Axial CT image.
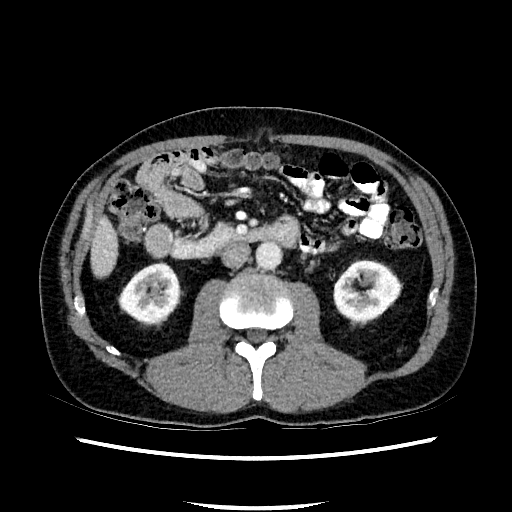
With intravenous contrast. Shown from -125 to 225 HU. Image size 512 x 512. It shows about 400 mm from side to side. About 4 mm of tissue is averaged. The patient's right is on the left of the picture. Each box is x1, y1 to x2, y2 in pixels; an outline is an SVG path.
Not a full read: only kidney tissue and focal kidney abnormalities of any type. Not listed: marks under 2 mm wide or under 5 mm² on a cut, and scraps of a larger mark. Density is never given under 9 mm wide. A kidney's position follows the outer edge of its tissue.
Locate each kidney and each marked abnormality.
Right kidney tissue: x1=118 y1=262 x2=182 y2=326, cut through its lower pole. Left kidney tissue: x1=332 y1=258 x2=403 y2=325, cut through its lower pole.
No focal abnormality is marked in either kidney on this image.